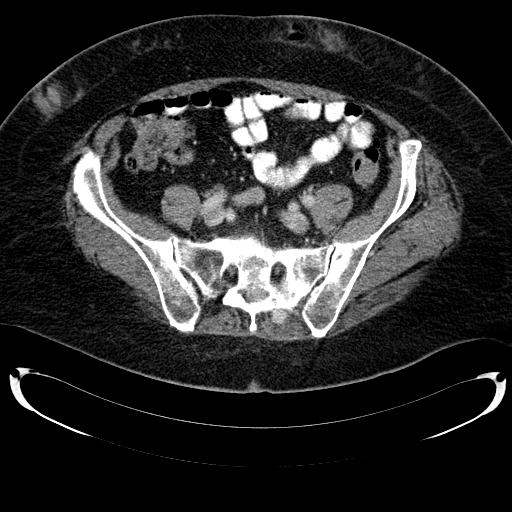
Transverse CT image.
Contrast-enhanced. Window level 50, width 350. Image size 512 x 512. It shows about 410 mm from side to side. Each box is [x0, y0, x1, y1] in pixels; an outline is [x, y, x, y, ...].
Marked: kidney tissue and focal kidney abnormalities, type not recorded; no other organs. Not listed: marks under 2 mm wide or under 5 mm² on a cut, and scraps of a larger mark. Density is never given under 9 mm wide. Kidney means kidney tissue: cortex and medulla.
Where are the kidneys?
The slice lies below the level of the kidney, by roughly 5 cm; no kidney tissue is cut.
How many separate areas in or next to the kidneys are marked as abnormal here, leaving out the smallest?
None.